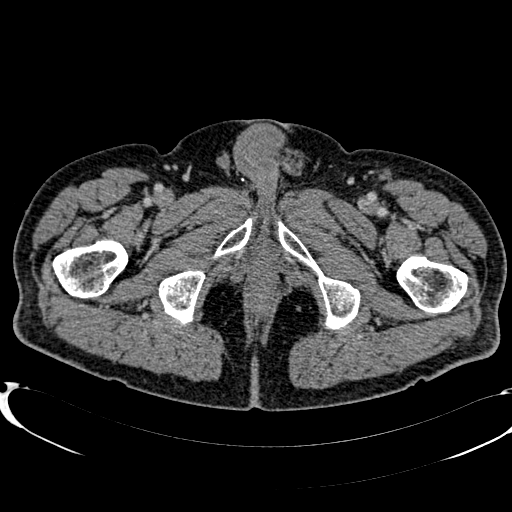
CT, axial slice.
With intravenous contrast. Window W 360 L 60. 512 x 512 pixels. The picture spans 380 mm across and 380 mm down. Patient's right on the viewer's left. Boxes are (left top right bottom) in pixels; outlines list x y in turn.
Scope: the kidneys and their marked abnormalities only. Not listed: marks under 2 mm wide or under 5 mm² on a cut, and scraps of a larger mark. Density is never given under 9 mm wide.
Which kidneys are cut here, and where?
This slice is about 19 cm below the level of the kidney and shows no kidney.
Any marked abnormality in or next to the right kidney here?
No.
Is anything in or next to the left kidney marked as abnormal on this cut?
No.